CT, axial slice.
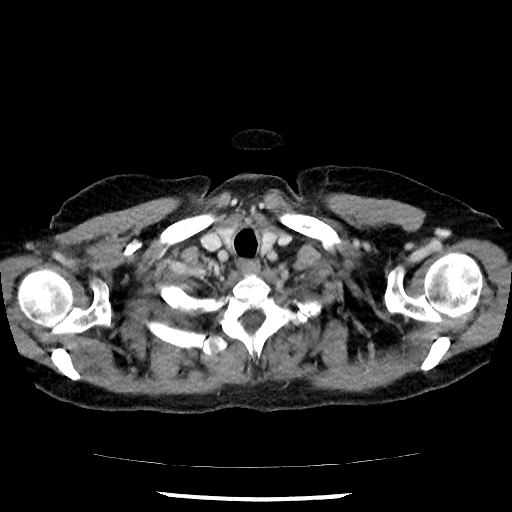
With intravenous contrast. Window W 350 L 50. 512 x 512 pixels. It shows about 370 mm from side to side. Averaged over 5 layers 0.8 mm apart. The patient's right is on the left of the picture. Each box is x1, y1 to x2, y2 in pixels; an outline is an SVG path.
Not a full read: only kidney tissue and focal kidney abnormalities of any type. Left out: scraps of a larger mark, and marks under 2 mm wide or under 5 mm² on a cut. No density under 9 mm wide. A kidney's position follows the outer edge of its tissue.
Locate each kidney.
This slice is about 27 cm above the level of the kidneys and shows no kidney.
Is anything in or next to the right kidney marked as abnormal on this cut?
No.
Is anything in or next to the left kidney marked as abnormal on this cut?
No.